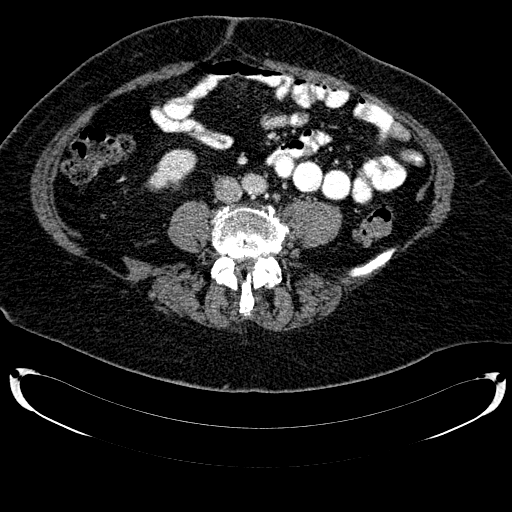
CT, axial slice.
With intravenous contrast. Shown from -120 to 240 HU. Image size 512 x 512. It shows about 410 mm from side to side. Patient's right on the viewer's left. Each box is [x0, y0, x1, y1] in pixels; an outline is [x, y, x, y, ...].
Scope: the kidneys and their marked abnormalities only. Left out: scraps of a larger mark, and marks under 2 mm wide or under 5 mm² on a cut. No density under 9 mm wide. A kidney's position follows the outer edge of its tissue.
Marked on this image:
Right kidney [149, 150, 197, 187]. No left kidney on this image.
No focal lesion is recorded in the right kidney on this cut.